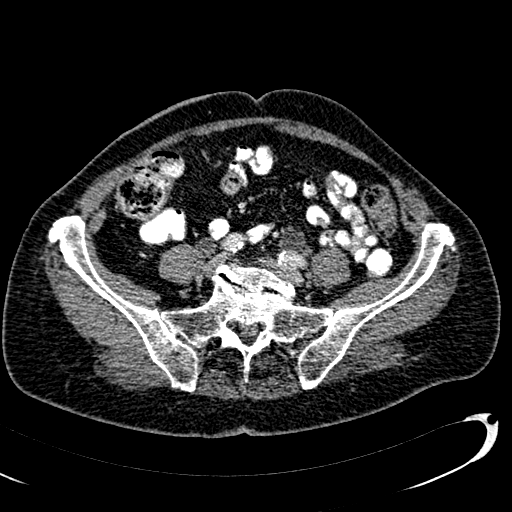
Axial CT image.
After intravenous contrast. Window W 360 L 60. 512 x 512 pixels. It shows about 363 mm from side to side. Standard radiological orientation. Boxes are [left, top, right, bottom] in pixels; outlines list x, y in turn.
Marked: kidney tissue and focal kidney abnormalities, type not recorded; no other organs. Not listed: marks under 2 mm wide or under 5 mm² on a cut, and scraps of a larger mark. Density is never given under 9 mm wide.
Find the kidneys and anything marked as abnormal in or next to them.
No kidney is on this slice, which lies roughly 3 cm below the level of the kidneys.